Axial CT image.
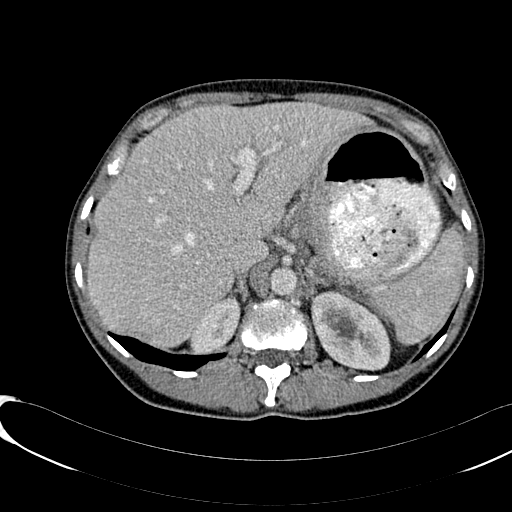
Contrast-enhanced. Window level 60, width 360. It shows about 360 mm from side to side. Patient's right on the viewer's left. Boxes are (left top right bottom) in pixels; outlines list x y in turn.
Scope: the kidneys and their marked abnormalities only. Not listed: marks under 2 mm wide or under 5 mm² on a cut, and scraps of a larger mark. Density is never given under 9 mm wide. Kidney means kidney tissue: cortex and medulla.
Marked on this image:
The right renal parenchyma is at (190 298 242 355), at the level of its upper third. Left kidney (309 291 392 372), at the level of its upper third.
No abnormality is recorded in either kidney on this cut.